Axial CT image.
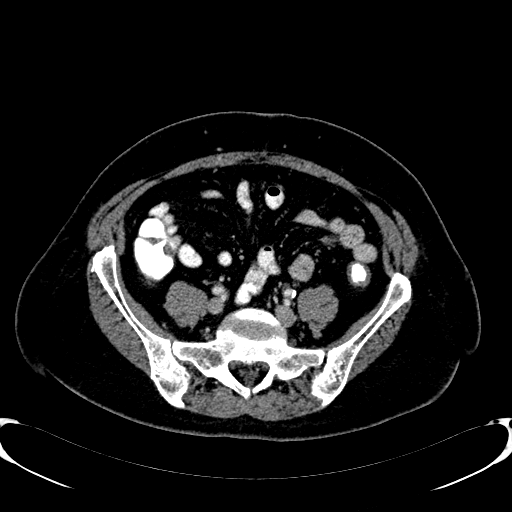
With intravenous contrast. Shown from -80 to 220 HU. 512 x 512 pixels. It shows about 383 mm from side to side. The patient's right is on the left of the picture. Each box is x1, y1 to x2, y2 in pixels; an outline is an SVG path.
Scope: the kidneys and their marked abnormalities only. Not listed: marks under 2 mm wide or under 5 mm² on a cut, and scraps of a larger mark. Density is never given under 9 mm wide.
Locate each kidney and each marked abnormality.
The slice lies below the level of the kidneys, by about 5 cm; no kidney tissue is cut.